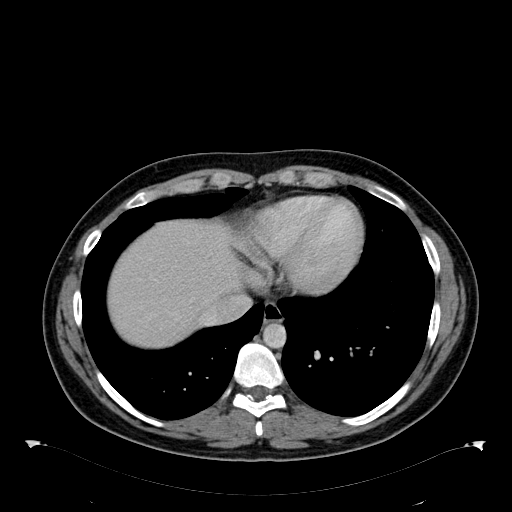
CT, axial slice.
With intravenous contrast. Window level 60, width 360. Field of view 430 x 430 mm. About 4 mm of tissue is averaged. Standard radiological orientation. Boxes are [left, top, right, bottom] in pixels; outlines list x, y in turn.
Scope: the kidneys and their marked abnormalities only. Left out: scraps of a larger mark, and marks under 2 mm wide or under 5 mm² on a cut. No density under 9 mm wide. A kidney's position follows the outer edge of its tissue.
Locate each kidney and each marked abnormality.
The slice lies above the level of the kidneys, by roughly 7 cm; no kidney tissue is cut.